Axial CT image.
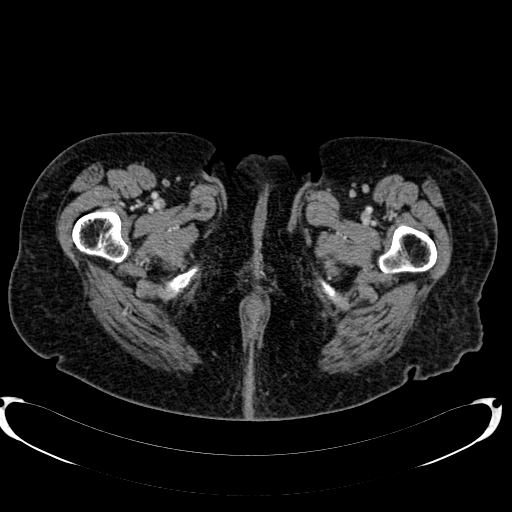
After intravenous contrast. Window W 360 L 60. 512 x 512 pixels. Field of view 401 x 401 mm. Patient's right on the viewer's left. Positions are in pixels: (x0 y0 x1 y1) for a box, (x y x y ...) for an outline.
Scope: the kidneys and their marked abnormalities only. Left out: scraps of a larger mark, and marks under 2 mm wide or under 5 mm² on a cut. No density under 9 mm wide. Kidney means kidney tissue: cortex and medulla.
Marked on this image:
No kidney is on this slice, which lies about 20 cm below the level of the kidneys.